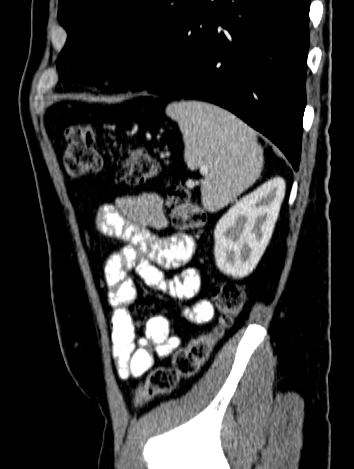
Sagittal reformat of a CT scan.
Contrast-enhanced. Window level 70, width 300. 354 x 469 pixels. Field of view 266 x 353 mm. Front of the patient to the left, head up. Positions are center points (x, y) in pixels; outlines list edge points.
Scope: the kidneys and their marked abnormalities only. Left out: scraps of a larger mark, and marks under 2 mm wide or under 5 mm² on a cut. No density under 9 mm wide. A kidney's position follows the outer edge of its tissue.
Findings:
Left kidney tissue: outline (273, 178) (280, 178) (284, 180) (285, 193) (281, 201) (281, 205) (279, 207) (279, 217) (275, 225) (273, 235) (270, 238) (259, 263) (253, 271) (242, 279) (231, 279) (218, 267) (215, 261) (215, 227) (225, 212) (228, 211) (249, 193) (267, 183).
The left kidney shows no marked focal lesion here.